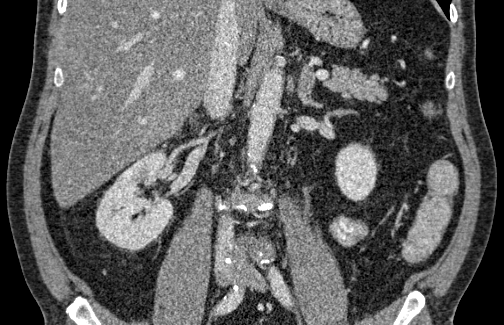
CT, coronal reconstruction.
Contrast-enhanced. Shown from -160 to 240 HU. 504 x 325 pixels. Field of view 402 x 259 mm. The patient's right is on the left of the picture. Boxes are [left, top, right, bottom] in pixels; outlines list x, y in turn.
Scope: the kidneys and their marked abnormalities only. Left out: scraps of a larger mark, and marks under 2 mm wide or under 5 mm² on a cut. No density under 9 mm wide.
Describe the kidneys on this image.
Right kidney [94, 149, 175, 252]. The left renal parenchyma is at [334, 144, 379, 204].
No focal abnormality is marked in either kidney on this image.